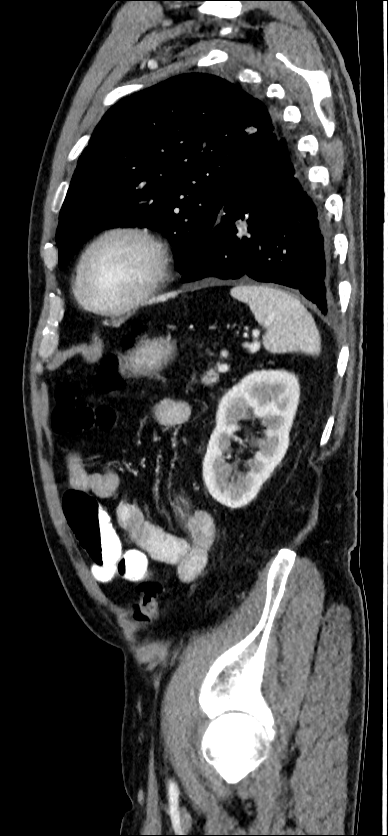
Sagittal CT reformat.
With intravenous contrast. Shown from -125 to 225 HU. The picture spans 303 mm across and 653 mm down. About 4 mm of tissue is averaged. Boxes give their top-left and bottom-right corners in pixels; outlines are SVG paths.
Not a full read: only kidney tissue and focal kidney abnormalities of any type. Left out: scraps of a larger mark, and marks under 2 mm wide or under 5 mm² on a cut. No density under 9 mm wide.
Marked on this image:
Left kidney tissue: x1=201 y1=368 x2=302 y2=511.
No focal abnormality is recorded in the left kidney on this cut.